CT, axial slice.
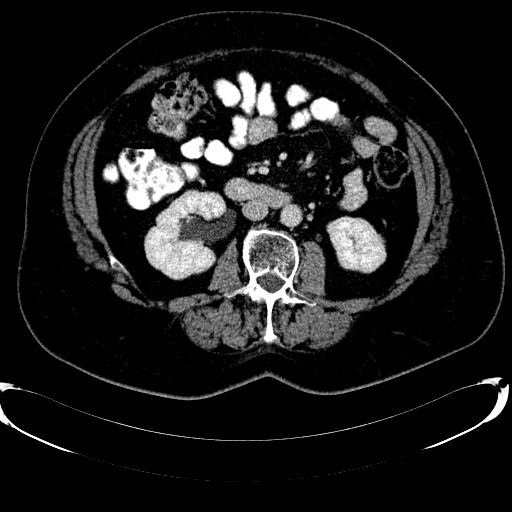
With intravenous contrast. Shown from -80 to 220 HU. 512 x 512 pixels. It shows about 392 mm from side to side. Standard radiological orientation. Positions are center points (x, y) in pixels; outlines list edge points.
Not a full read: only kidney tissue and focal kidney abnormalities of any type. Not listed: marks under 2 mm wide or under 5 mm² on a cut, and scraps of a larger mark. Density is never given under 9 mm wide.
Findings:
Right kidney tissue: outline (193, 191) (202, 193) (212, 192) (221, 196) (224, 199) (225, 211) (223, 214) (216, 217) (215, 220) (213, 217) (207, 217) (200, 212) (194, 212) (182, 221) (179, 229) (172, 237) (171, 241) (175, 244) (197, 242) (204, 248) (210, 250) (214, 255) (215, 261) (210, 267) (202, 272) (188, 276) (183, 279) (175, 279) (169, 276) (161, 269) (155, 268) (150, 262) (149, 263) (146, 255) (146, 237) (151, 229) (156, 225) (157, 216) (159, 217) (170, 206) (172, 202) (177, 200) (179, 197) (186, 192). Left kidney tissue: outline (341, 217) (362, 218) (365, 221) (367, 221) (372, 229) (381, 238) (384, 239) (387, 247) (385, 261) (373, 271) (360, 272) (352, 270) (345, 267) (339, 261) (335, 248) (331, 241) (328, 224) (332, 220), cut through its lower pole.
No focal abnormality is marked in either kidney on this image.